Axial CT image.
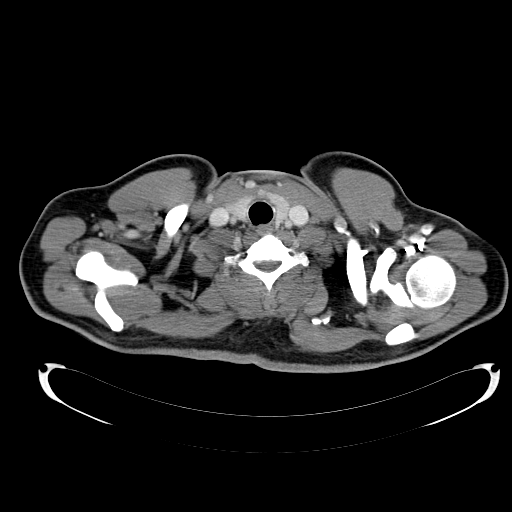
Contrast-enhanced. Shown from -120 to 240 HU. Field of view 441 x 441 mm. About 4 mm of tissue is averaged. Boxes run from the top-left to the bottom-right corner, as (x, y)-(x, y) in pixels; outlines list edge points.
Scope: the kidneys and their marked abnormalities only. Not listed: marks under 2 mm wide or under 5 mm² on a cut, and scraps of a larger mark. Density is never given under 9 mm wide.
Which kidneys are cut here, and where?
The slice lies above the level of the kidneys, by about 26 cm; no kidney tissue is cut.
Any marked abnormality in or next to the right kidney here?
No.
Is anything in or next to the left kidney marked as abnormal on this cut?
No.